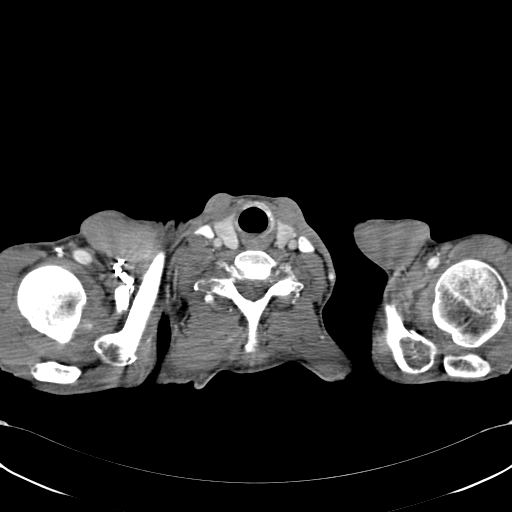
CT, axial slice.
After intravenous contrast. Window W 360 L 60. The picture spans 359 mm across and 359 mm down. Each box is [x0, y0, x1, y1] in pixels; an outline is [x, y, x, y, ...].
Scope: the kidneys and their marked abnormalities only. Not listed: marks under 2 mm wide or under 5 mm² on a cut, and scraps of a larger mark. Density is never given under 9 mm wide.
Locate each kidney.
No kidney is on this slice, which lies about 33 cm above the level of the kidney.
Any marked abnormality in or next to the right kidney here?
No.
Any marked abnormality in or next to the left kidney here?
No.